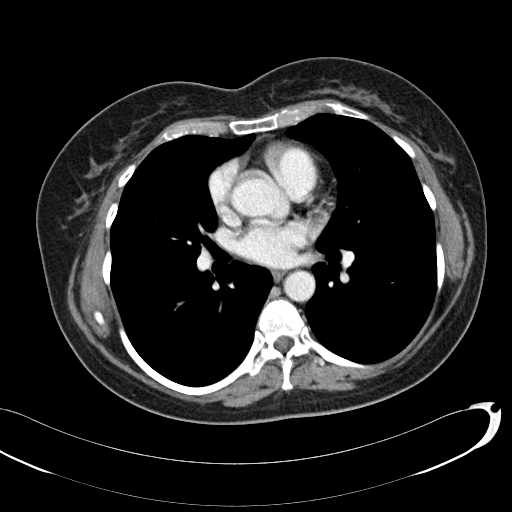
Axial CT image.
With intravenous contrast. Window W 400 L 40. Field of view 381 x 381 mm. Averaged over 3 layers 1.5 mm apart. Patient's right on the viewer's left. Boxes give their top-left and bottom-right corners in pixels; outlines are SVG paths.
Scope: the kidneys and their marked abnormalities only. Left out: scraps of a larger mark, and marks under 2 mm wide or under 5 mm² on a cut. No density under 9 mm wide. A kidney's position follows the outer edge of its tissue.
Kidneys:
No kidney is on this slice, which lies roughly 14 cm above the level of the kidneys.